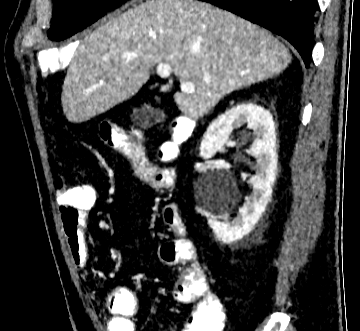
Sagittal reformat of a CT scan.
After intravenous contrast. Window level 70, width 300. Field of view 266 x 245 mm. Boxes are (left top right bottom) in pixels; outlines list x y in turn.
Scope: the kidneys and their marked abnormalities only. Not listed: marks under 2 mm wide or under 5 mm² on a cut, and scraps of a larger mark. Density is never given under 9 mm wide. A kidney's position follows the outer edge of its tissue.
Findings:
Right kidney tissue: outline (241 103 257 104 267 110 272 115 277 137 277 173 276 180 273 186 273 195 270 198 268 209 262 220 258 224 258 226 245 238 238 242 233 244 224 244 215 237 208 223 208 218 211 217 214 219 222 220 224 217 234 217 239 214 239 210 246 203 247 197 253 190 251 188 250 180 255 172 255 159 250 148 254 141 254 136 249 127 246 124 244 124 240 125 232 132 232 143 227 146 223 151 218 152 214 156 210 158 203 158 200 155 200 145 202 138 211 123 228 109).
The right kidney shows no marked focal lesion here.